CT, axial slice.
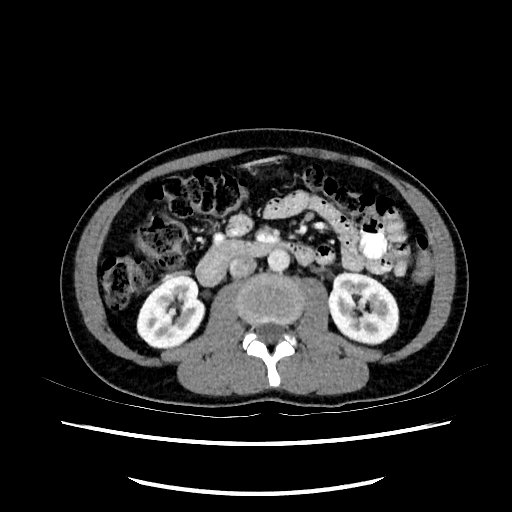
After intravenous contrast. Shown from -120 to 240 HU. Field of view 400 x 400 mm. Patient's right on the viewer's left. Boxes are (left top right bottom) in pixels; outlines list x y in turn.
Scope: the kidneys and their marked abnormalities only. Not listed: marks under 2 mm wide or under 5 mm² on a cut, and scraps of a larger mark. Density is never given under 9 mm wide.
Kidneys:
The right renal parenchyma is at (135 274 206 349). Left kidney (327 271 400 346).
No focal abnormality is marked in either kidney on this image.